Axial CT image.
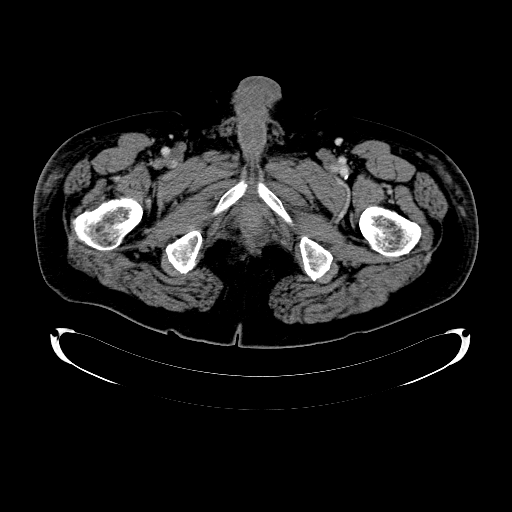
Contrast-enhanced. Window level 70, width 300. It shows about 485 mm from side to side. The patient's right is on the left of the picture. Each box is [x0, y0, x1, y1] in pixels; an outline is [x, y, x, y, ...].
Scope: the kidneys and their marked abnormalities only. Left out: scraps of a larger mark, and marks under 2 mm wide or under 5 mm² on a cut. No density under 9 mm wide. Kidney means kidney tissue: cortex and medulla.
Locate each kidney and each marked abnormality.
No kidney is on this slice, which lies about 20 cm below the level of the kidneys.